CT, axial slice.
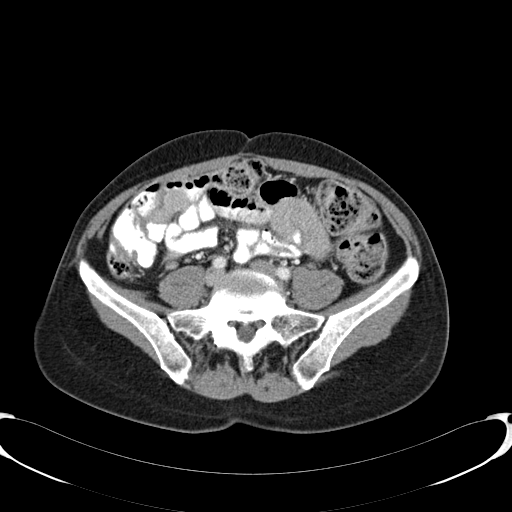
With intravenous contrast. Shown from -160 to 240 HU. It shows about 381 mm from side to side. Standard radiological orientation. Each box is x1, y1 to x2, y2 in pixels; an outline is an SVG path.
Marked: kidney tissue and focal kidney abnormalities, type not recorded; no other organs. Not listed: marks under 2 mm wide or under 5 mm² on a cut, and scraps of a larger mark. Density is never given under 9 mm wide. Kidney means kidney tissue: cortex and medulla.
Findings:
The slice lies below the level of the kidneys, by roughly 6 cm; no kidney tissue is cut.